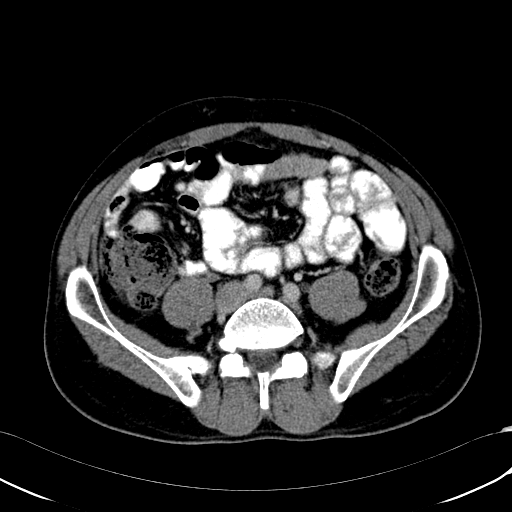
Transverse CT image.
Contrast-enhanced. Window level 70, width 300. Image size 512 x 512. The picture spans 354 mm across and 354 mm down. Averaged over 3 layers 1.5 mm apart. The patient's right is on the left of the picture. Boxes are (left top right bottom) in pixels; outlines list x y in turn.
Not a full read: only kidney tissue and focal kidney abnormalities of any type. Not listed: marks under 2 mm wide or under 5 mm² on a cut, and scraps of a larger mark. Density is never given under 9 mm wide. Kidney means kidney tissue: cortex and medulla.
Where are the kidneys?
The slice lies below the level of the kidneys, by roughly 4 cm; no kidney tissue is cut.
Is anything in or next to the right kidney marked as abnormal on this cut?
No.
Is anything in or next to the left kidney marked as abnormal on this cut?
No.